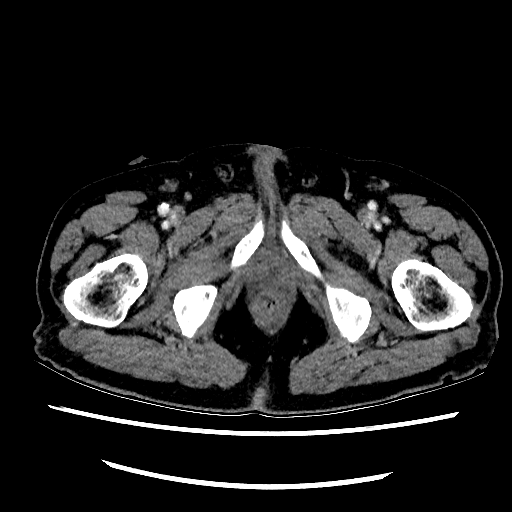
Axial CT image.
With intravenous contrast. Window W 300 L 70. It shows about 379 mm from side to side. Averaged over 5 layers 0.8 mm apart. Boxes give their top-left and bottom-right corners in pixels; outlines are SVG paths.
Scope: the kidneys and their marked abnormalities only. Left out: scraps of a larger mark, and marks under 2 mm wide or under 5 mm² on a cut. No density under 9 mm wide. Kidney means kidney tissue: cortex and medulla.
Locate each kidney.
The slice lies below the level of the kidneys, by roughly 22 cm; no kidney tissue is cut.
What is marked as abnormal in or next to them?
None.